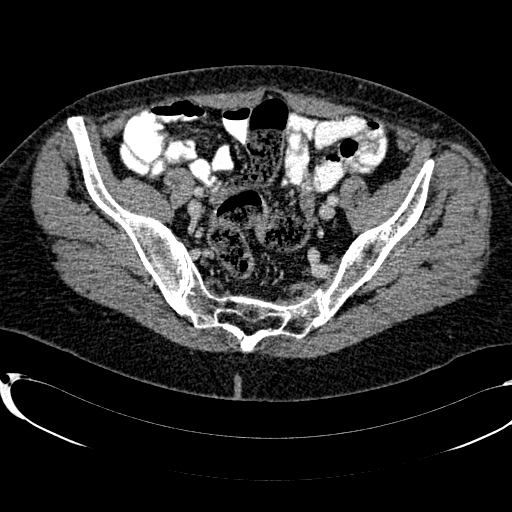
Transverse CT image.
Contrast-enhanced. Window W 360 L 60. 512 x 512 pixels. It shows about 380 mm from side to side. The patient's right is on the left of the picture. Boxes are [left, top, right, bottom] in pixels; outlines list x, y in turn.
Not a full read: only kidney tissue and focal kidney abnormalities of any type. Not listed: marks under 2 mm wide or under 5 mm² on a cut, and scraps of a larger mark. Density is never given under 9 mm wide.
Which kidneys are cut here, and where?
No kidney is on this slice, which lies about 6 cm below the level of the kidneys.
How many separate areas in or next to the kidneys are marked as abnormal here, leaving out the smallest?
None.